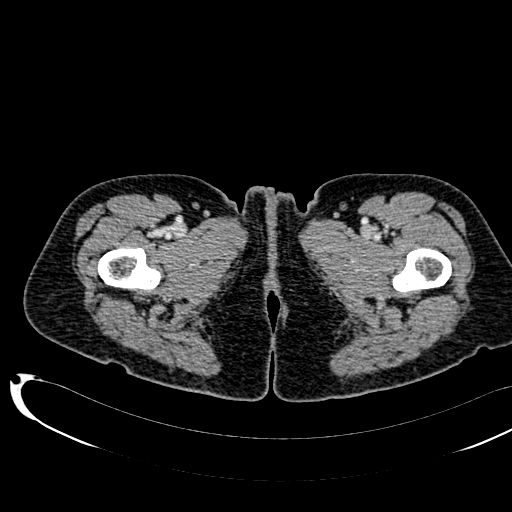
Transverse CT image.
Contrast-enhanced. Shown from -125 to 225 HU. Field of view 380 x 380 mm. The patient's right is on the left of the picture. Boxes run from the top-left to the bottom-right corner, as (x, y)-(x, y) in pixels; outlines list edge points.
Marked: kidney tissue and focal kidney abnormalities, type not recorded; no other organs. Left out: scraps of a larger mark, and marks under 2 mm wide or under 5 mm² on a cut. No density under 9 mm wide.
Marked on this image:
No kidney is on this slice, which lies about 23 cm below the level of the kidneys.